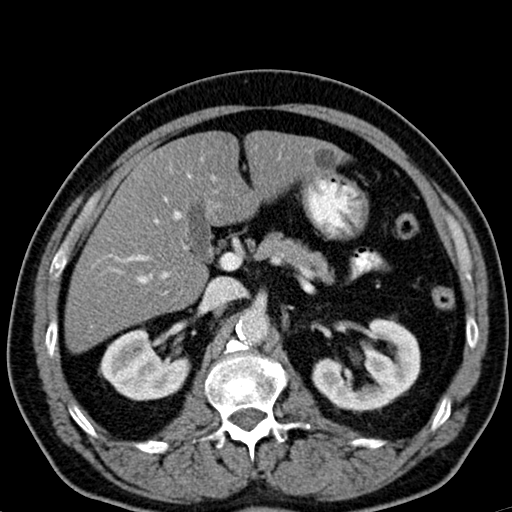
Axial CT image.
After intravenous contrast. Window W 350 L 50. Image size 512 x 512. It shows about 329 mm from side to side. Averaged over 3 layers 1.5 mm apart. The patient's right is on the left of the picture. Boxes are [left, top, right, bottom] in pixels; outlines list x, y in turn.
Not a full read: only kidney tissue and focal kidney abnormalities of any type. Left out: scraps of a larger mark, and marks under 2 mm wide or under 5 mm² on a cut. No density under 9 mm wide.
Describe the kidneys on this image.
Right kidney tissue: outline [139, 330, 145, 331, 147, 333, 151, 349, 158, 359, 166, 367, 184, 362, 187, 363, 187, 375, 175, 392, 157, 399, 136, 400, 127, 397, 126, 395, 120, 392, 104, 376, 101, 370, 101, 363, 102, 358, 109, 346, 114, 341, 130, 333, 131, 331], at the level of its interpolar region. Left kidney tissue: outline [373, 320, 385, 320, 388, 322, 396, 323, 396, 325, 406, 328, 413, 334, 420, 348, 420, 372, 418, 377, 415, 378, 413, 382, 414, 384, 410, 385, 410, 388, 404, 390, 404, 392, 401, 394, 402, 395, 398, 396, 396, 398, 397, 399, 393, 400, 384, 407, 365, 410, 348, 410, 332, 402, 326, 396, 319, 392, 314, 383, 314, 374, 317, 366, 320, 363, 324, 361, 333, 361, 339, 365, 340, 371, 338, 376, 351, 389, 357, 392, 367, 387, 373, 387, 376, 384, 376, 382, 365, 363, 366, 346, 380, 354, 389, 357, 388, 358, 393, 362, 397, 362, 399, 361, 393, 358, 398, 358, 400, 354, 396, 347, 396, 344, 392, 340, 371, 333, 369, 326], cut through its interpolar region.
No focal abnormality is marked in either kidney on this image.